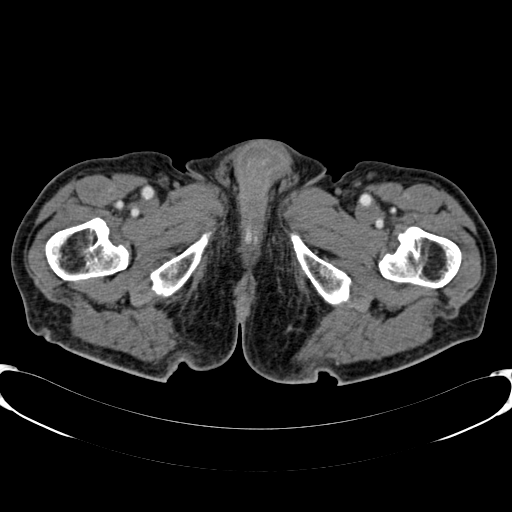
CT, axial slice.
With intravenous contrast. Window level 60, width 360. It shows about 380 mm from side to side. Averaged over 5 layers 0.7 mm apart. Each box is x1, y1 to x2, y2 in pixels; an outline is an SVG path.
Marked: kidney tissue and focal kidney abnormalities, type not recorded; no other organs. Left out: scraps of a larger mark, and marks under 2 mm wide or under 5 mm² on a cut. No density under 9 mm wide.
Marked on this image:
This slice is roughly 26 cm below the level of the kidneys and shows no kidney.